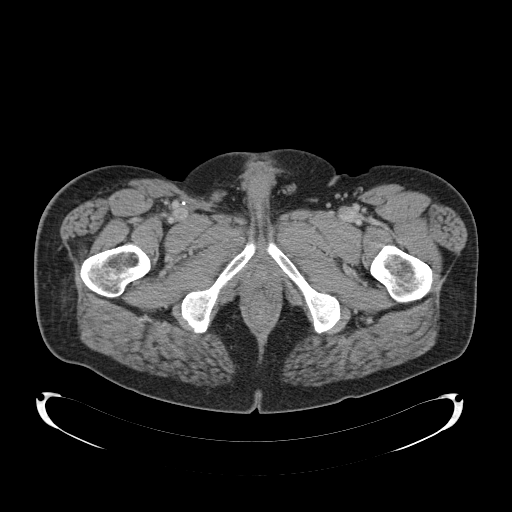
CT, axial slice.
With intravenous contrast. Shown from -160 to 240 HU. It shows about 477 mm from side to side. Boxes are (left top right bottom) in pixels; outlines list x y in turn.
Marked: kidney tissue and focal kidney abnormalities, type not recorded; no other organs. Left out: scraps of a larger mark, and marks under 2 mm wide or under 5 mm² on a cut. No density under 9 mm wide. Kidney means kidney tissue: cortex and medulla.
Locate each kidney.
No kidney is on this slice, which lies roughly 25 cm below the level of the kidneys.
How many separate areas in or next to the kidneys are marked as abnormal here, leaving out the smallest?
None.